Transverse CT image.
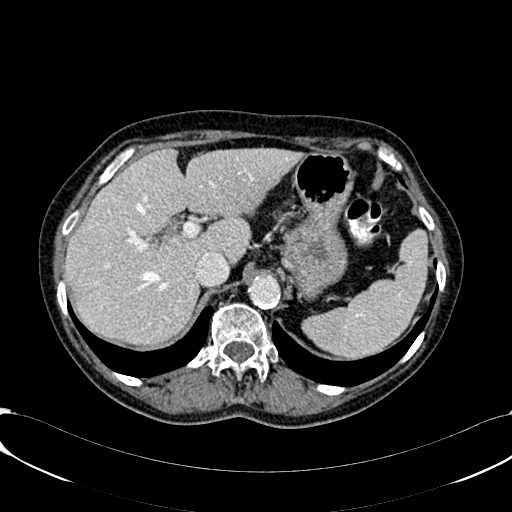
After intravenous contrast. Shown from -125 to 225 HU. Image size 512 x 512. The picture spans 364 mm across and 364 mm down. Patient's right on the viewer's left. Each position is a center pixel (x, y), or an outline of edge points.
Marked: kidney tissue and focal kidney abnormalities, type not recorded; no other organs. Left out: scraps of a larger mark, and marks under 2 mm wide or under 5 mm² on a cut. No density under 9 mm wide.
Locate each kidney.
No kidney is on this slice, which lies roughly 3 cm above the level of the kidneys.
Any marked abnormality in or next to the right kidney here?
No.
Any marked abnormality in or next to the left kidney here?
No.